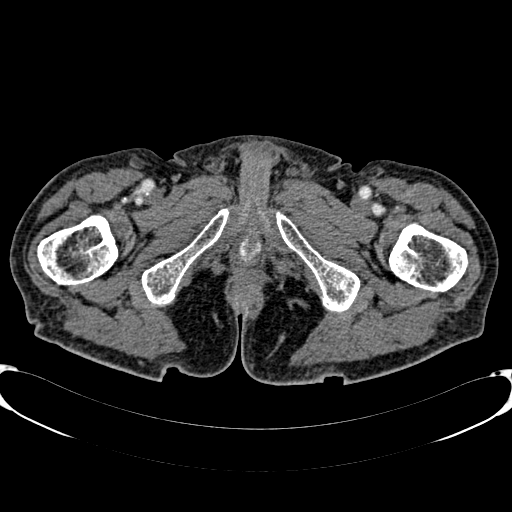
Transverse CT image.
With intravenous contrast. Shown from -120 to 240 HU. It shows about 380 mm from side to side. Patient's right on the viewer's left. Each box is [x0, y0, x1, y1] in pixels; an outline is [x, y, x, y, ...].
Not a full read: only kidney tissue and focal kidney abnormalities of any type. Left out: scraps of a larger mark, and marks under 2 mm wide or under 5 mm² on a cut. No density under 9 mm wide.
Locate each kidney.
No kidney is on this slice, which lies roughly 25 cm below the level of the kidneys.
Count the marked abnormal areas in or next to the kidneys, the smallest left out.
None.